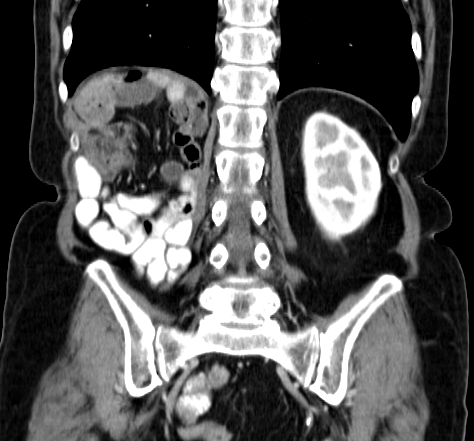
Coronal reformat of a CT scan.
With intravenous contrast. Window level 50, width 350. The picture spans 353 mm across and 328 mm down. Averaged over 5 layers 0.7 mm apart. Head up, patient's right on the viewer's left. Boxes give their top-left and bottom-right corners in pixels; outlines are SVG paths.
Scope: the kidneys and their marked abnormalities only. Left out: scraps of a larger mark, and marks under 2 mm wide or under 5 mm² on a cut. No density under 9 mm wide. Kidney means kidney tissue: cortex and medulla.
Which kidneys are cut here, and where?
No right kidney on this image. Left kidney tissue: x1=300 y1=109 x2=383 y2=240.
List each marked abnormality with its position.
No focal abnormality is marked in the left kidney on this image.